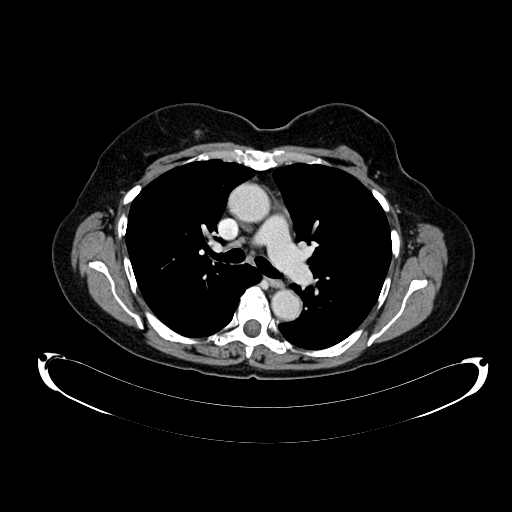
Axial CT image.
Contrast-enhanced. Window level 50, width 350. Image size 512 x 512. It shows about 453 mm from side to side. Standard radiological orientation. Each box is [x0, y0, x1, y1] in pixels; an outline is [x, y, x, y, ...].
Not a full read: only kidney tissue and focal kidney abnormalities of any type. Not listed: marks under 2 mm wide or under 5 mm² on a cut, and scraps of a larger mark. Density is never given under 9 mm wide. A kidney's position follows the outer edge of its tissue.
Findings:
This slice is roughly 17 cm above the level of the kidneys and shows no kidney.